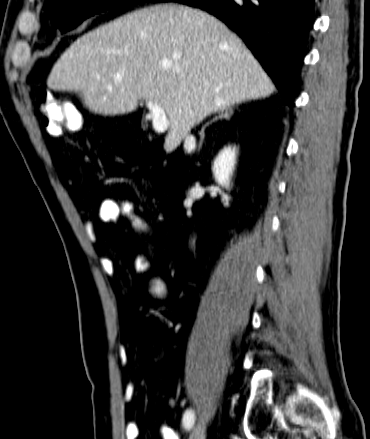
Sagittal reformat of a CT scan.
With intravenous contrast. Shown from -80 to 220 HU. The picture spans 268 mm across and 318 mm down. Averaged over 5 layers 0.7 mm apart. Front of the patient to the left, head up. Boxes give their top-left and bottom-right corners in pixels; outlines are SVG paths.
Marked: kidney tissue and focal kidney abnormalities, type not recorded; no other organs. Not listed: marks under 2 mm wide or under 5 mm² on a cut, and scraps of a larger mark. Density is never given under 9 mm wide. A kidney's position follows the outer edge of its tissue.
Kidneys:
Right kidney x1=211 y1=145 x2=239 y2=191.
No lesion is recorded in the right kidney on this cut.